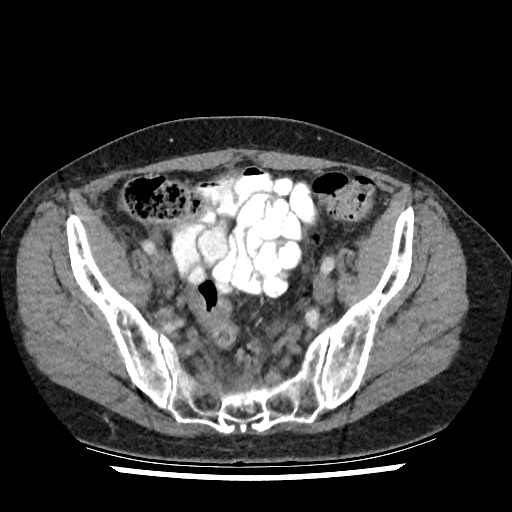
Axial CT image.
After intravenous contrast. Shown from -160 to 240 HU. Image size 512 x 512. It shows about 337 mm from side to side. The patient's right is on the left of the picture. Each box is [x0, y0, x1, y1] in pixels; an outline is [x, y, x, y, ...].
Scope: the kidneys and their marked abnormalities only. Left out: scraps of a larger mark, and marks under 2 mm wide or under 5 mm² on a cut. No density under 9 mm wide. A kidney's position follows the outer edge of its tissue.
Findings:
This slice is about 11 cm below the level of the kidneys and shows no kidney.